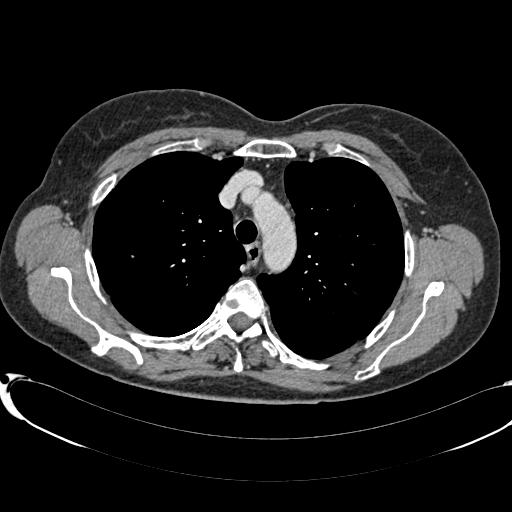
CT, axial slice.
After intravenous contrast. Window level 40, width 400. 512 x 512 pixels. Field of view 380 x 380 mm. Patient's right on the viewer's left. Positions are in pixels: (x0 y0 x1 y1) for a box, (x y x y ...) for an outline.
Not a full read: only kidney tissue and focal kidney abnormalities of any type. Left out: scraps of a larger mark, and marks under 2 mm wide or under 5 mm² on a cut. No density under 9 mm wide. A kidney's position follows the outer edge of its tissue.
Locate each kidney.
This slice is roughly 22 cm above the level of the kidneys and shows no kidney.
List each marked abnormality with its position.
None.